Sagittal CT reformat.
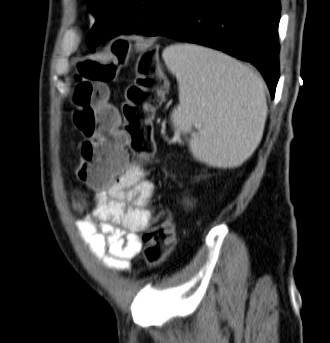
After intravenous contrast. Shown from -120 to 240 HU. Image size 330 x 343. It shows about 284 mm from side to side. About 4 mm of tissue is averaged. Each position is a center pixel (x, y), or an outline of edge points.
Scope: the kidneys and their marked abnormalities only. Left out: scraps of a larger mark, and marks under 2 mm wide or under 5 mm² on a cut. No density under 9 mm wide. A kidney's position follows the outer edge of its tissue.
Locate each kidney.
No left kidney tissue is outlined on this cut, only the focal abnormality.
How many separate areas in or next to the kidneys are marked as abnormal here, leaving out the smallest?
One.
Left renal focal abnormality, at center (188, 203); only its edge is cut here.